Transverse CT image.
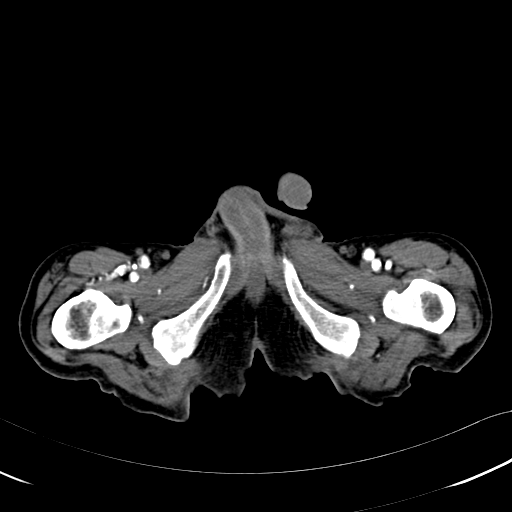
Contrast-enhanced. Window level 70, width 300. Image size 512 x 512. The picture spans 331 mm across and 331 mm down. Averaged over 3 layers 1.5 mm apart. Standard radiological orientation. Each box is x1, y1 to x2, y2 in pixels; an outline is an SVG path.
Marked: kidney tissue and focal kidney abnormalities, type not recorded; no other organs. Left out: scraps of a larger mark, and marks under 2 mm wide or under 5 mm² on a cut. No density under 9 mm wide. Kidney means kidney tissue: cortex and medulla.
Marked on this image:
This slice is about 25 cm below the level of the kidneys and shows no kidney.